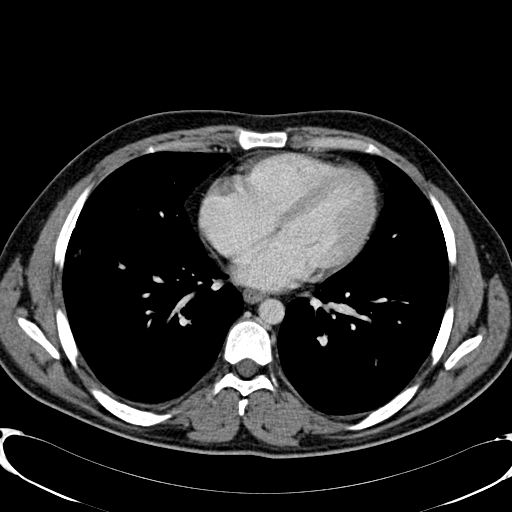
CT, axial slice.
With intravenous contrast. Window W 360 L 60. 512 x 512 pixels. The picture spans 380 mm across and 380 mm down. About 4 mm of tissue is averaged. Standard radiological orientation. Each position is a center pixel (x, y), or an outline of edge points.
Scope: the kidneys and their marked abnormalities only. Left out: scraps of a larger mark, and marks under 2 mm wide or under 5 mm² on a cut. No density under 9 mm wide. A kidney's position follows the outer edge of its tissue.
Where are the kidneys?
This slice is about 9 cm above the level of the kidneys and shows no kidney.
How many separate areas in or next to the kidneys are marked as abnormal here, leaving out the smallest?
None.